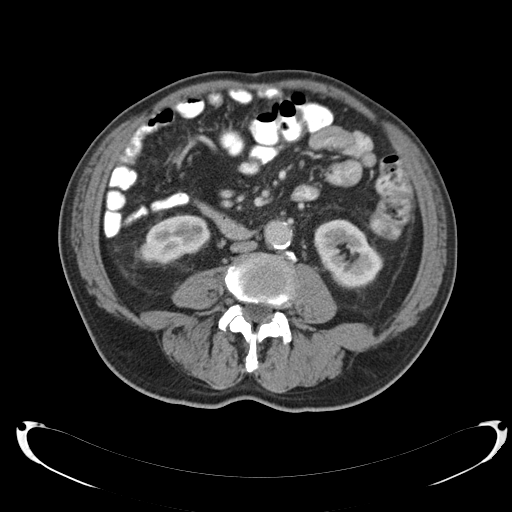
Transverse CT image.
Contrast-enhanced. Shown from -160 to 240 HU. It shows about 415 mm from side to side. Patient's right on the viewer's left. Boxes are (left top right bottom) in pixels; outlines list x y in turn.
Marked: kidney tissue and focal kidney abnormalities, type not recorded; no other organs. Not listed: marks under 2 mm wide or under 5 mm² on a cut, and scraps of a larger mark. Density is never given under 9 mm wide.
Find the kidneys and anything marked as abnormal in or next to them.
Right kidney tissue: outline (174 216 194 216 202 219 206 224 207 223 210 229 210 240 204 243 196 253 191 255 183 255 169 263 154 264 148 263 143 260 139 254 139 246 145 240 149 232 149 229 151 230 155 225 162 220), at the level of its lower pole. Left kidney tissue: outline (336 220 348 221 360 229 365 234 366 240 368 241 369 245 372 248 374 248 380 255 382 260 381 269 379 273 376 275 375 279 371 281 369 284 359 287 343 286 333 278 331 272 323 265 321 256 318 253 316 247 315 234 317 228 321 226 323 223), at the level of its lower pole.
Abnormality of the right kidney, medial part, 6 x 5 mm, at (194 226 203 234). 6 x 4 mm abnormality of the left kidney, posterior part, at (343 265 353 271).
Summary: two marked abnormalities.